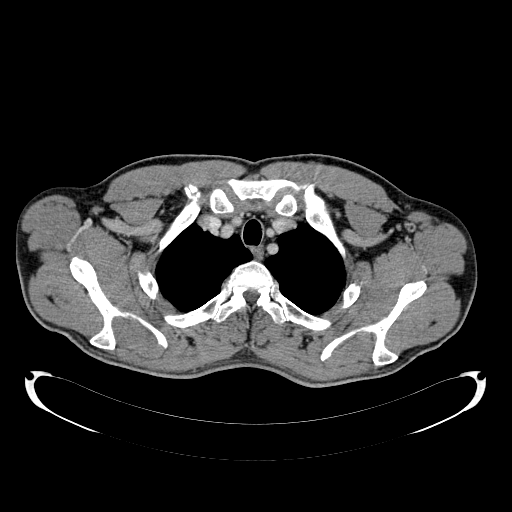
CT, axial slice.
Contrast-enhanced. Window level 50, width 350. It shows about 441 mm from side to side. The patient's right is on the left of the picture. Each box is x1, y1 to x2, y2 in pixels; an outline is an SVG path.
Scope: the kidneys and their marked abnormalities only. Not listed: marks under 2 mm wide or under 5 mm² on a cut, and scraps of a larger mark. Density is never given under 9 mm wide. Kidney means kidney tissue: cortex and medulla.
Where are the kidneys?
No kidney is on this slice, which lies roughly 26 cm above the level of the kidneys.
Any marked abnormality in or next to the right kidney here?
No.
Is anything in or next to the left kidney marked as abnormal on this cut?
No.